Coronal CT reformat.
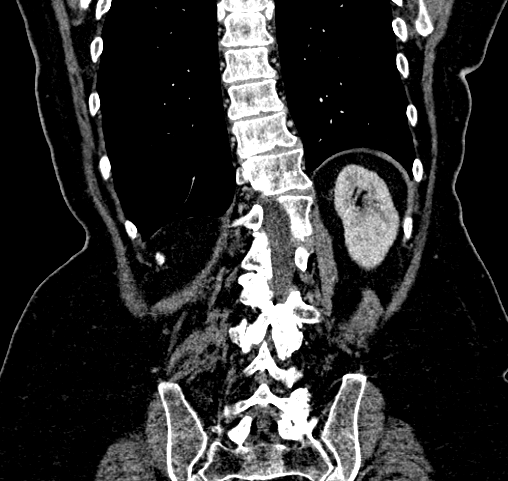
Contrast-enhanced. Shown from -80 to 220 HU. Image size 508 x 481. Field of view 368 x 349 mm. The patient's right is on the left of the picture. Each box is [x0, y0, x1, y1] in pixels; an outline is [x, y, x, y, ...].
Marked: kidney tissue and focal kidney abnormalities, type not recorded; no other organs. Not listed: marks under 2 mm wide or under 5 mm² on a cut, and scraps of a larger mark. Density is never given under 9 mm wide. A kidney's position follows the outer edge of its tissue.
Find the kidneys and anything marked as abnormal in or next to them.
The right kidney is not seen on this cut. Left kidney tissue: [332, 162, 402, 272].
The left kidney shows no marked focal abnormality here.